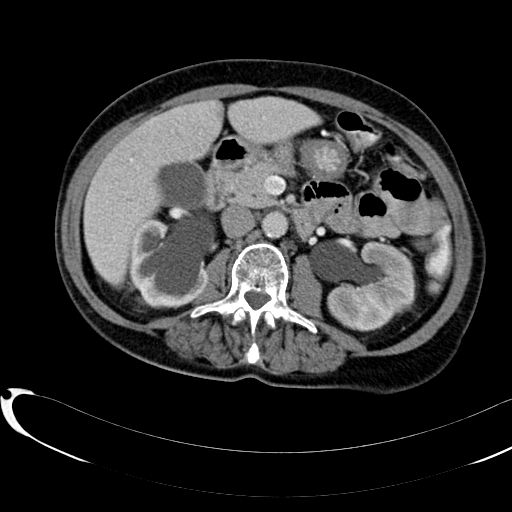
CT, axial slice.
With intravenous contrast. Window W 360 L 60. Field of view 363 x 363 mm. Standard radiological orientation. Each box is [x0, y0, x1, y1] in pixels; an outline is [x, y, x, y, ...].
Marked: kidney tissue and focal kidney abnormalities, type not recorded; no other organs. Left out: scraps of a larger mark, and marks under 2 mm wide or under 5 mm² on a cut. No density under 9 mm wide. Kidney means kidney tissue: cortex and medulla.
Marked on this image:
Right kidney [127, 219, 209, 309]. The left renal parenchyma is at [325, 240, 418, 333], at the level of its middle third.
No abnormality is recorded in either kidney on this cut.